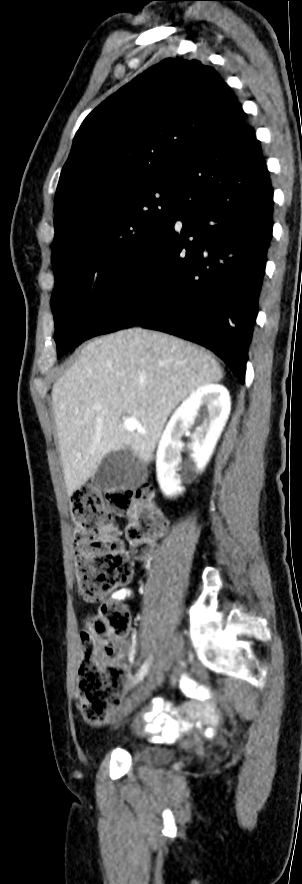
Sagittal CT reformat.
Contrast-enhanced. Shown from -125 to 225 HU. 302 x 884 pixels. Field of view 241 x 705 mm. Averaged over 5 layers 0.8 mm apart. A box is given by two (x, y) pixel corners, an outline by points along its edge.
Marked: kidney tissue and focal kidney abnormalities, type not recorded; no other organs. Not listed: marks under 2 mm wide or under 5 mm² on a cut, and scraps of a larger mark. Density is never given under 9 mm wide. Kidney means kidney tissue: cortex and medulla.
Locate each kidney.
Right kidney tissue: outline (209, 384) (219, 384) (226, 388) (229, 392) (231, 397) (231, 408) (229, 416) (222, 430) (222, 434) (215, 444) (212, 456) (206, 467) (202, 471) (195, 468) (192, 461) (191, 440) (185, 436) (177, 441) (176, 444) (182, 448) (182, 458) (179, 464) (179, 469) (181, 478) (180, 481) (184, 490) (172, 497) (168, 497) (162, 491) (157, 480) (156, 454) (157, 448) (161, 440) (161, 435) (166, 428) (173, 413) (186, 399) (197, 389).
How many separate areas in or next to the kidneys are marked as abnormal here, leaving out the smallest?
None.
The right kidney shows no marked focal abnormality here.